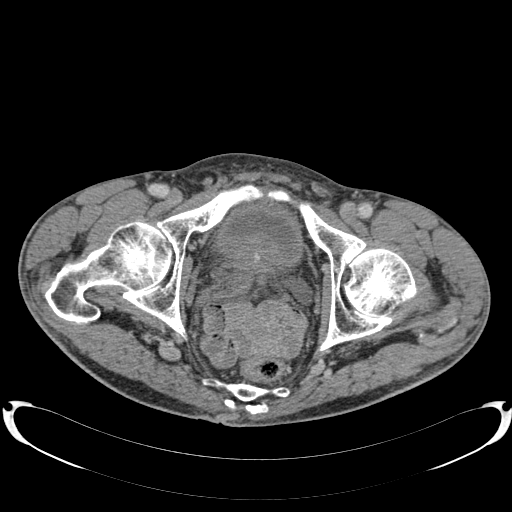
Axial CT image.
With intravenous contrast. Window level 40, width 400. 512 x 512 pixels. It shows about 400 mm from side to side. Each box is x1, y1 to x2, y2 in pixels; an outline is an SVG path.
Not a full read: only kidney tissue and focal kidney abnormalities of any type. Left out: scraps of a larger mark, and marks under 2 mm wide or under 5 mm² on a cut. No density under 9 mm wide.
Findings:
No kidney is on this slice, which lies roughly 15 cm below the level of the kidneys.